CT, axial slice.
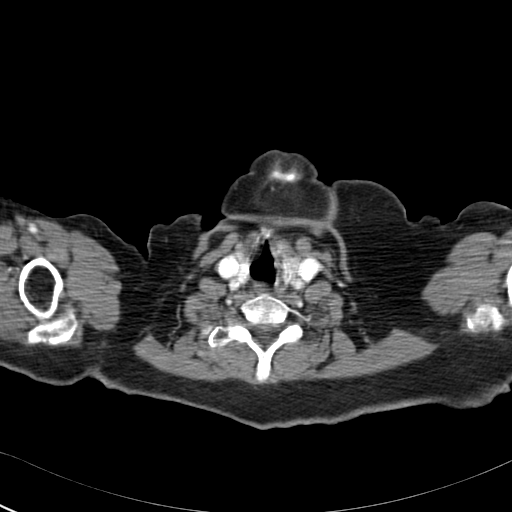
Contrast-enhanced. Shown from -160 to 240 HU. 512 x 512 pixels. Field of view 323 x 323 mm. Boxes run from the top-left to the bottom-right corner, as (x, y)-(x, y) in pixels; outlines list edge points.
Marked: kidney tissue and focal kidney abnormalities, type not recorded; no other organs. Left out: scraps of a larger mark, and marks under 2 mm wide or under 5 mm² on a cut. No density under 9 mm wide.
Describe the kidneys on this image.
The slice lies above the level of the kidneys, by roughly 27 cm; no kidney tissue is cut.